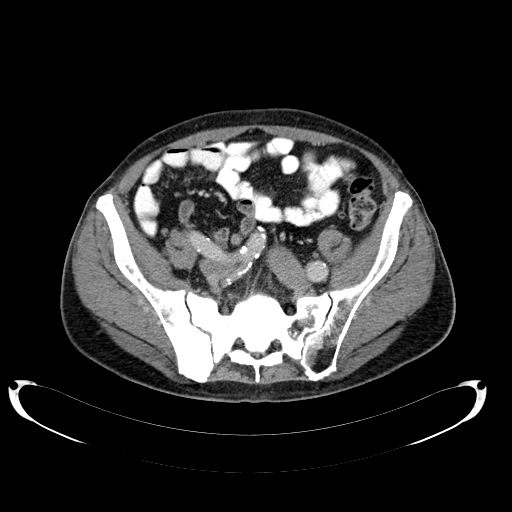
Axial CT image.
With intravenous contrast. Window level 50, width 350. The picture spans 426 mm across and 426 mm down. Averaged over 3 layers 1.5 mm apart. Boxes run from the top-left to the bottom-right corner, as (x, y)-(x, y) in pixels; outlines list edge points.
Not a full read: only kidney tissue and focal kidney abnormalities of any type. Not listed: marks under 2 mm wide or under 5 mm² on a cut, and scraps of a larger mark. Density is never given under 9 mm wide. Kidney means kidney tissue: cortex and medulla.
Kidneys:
This slice is about 7 cm below the level of the kidneys and shows no kidney.